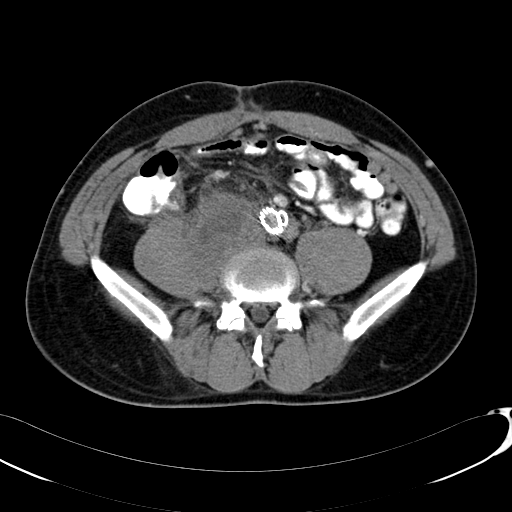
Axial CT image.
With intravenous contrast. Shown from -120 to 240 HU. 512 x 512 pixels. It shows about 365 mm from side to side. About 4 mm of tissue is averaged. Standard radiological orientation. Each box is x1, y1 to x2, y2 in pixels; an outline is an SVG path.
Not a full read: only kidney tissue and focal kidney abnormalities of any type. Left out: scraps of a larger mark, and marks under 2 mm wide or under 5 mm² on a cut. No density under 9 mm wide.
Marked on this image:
No kidney is on this slice, which lies about 5 cm below the level of the kidneys.